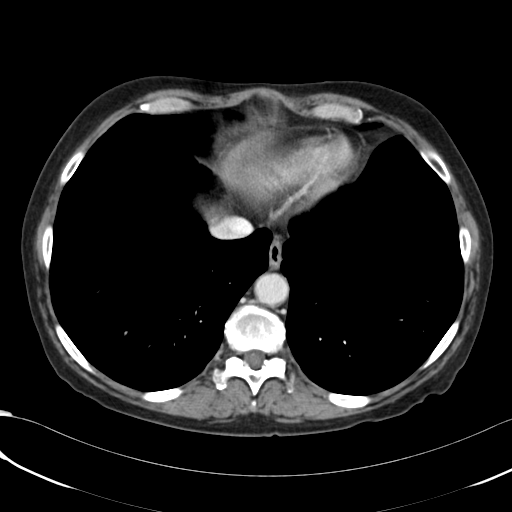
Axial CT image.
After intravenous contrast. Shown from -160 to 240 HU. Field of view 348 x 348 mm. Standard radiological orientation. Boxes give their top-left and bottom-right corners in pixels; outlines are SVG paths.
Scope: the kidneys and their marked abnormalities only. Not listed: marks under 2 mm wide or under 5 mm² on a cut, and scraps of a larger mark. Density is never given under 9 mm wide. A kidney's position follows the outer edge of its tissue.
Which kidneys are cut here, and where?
The slice lies above the level of the kidneys, by about 5 cm; no kidney tissue is cut.
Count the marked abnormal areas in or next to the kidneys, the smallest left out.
None.